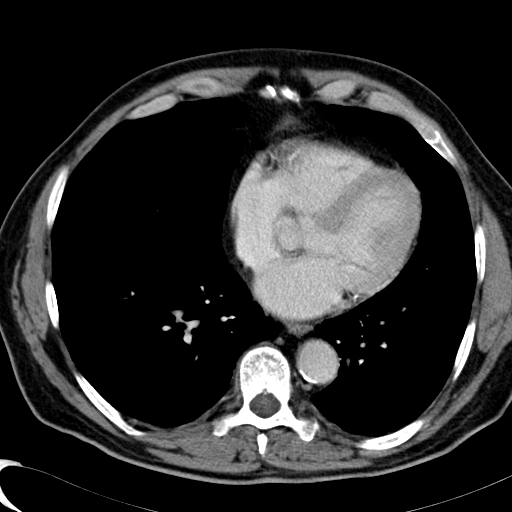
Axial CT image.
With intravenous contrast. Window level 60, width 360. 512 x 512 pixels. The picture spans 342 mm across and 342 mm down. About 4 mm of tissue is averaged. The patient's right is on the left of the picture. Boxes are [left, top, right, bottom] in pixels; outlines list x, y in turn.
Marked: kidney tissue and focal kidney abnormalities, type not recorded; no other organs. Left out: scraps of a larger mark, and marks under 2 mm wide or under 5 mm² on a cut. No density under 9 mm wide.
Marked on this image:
The slice lies above the level of the kidneys, by roughly 9 cm; no kidney tissue is cut.